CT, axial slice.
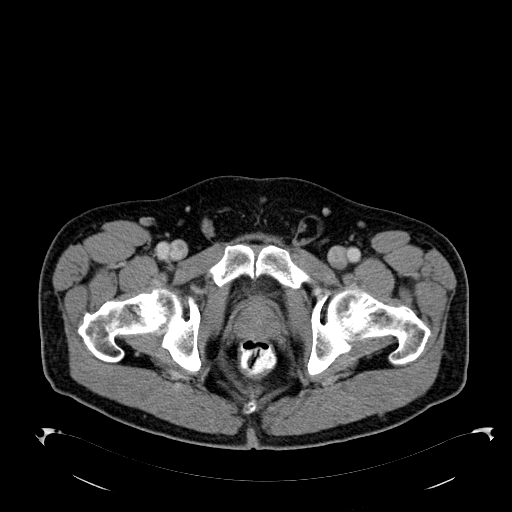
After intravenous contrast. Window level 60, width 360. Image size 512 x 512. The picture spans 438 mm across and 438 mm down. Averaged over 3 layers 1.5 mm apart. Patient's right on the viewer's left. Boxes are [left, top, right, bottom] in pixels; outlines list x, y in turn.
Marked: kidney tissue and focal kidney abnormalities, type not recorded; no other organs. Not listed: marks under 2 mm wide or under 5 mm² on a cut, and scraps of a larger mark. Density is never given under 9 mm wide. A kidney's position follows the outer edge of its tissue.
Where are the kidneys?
The slice lies below the level of the kidneys, by roughly 18 cm; no kidney tissue is cut.
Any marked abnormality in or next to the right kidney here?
No.
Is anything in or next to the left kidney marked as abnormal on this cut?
No.